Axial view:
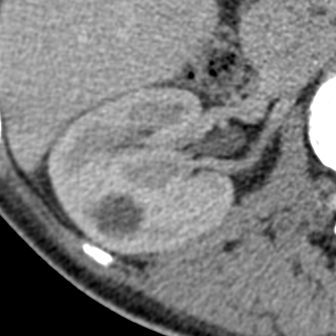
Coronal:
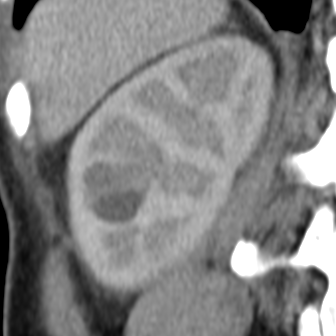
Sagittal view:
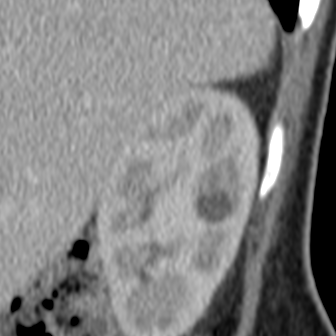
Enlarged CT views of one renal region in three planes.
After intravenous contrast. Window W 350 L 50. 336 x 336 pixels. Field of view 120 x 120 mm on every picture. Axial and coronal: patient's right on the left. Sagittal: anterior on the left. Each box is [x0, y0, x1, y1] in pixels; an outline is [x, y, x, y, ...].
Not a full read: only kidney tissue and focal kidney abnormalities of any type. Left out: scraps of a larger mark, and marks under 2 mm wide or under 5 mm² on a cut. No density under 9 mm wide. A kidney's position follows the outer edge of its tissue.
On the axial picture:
Right kidney tissue: [45, 85, 236, 255]; the slice crosses its middle third.
Lesion of the right kidney, posterior part, 18 x 15 mm, at [91, 193, 146, 239]; average density 15 HU, close to water in density.
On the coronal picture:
Right kidney [66, 30, 277, 295].
- 19 x 14 mm lesion of the right kidney, lateral middle third, at [91, 185, 147, 226].
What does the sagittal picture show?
The right renal parenchyma is at [95, 86, 261, 335].
15 x 13 mm lesion of the right kidney, posterior middle third, at [193, 186, 238, 226].
Axial [91, 193, 146, 239], coronal [91, 185, 147, 226] and sagittal [193, 186, 238, 226] show the same lesion: right kidney, posterior middle third, 19 mm wide, 15 mm deep and 13 mm tall on these cuts.